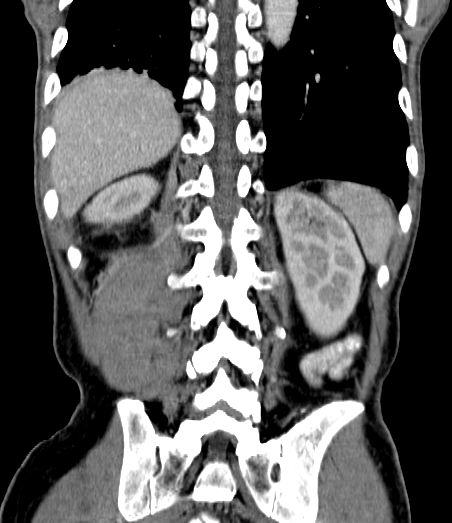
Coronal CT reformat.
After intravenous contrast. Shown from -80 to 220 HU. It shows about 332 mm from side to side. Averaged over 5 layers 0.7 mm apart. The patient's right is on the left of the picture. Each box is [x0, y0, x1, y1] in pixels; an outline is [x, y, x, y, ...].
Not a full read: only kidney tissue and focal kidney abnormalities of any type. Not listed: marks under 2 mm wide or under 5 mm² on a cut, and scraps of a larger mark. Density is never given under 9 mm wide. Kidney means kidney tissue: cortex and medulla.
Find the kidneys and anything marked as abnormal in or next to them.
Right kidney tissue: [82, 174, 159, 229]. Left kidney tissue: [273, 184, 367, 341].
No lesion is recorded in either kidney on this cut.